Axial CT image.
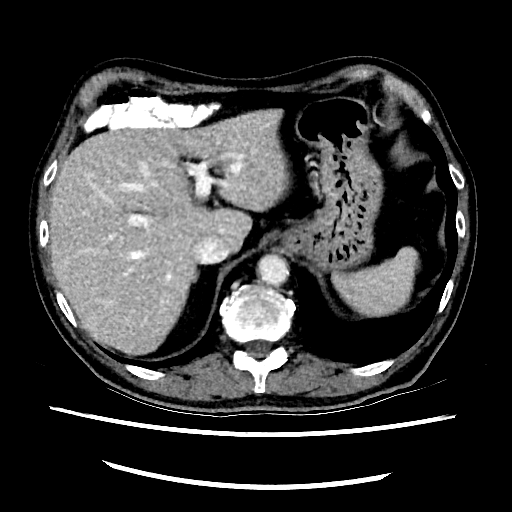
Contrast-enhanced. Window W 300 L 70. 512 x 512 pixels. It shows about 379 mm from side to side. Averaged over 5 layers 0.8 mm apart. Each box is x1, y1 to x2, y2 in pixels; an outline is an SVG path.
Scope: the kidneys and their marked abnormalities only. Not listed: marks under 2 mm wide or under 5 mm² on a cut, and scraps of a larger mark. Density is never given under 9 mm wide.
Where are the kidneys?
The slice lies above the level of the kidneys, by roughly 3 cm; no kidney tissue is cut.
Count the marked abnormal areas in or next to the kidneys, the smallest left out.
None.